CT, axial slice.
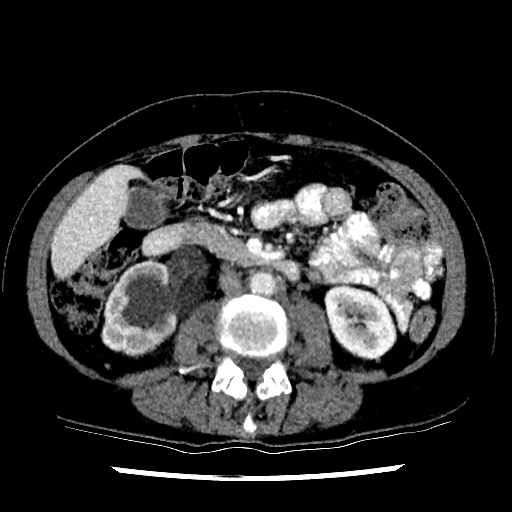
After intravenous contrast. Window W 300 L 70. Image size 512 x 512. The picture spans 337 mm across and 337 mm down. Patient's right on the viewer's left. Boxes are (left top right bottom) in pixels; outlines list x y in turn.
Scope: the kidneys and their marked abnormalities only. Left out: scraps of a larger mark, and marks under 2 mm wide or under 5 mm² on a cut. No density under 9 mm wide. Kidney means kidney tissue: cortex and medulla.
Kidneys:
Right kidney tissue: (101 259 178 358). Left kidney (323 285 399 362); the slice crosses its lower third.
No focal abnormality is marked in either kidney on this image.